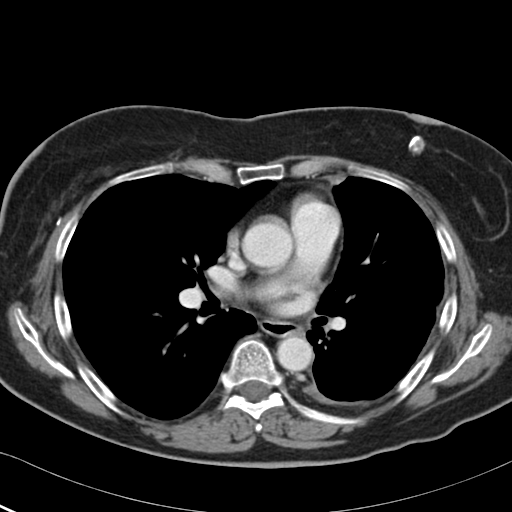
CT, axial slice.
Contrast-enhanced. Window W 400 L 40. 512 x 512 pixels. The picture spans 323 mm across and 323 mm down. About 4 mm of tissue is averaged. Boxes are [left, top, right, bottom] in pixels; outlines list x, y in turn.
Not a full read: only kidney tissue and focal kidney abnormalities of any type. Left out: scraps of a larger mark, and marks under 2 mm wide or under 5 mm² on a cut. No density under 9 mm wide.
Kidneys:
This slice is roughly 14 cm above the level of the kidneys and shows no kidney.